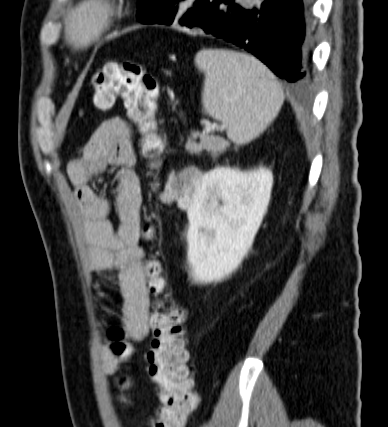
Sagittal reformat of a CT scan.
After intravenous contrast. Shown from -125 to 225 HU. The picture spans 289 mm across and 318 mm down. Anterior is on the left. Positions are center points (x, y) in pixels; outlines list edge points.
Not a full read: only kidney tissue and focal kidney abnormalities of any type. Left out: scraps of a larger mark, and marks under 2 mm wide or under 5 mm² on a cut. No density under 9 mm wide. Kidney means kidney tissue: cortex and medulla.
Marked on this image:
Left kidney tissue: outline (223, 167) (237, 168) (244, 172) (255, 170) (258, 168) (266, 168) (270, 171) (271, 174) (273, 185) (272, 199) (267, 207) (254, 242) (236, 270) (220, 280) (212, 283) (204, 283) (199, 282) (191, 277) (192, 270) (188, 264) (187, 256) (189, 221) (187, 218) (187, 213) (185, 210) (196, 204) (195, 196) (202, 194) (199, 194) (199, 191) (203, 189) (212, 188) (204, 188) (201, 186) (200, 181) (203, 172) (208, 173) (217, 168).
39 by 30 mm lesion of the left kidney, anterior part, outline (189, 167) (198, 168) (202, 172) (203, 176) (200, 182) (203, 187) (212, 189) (204, 189) (199, 192) (198, 192) (202, 195) (198, 195) (195, 197) (196, 205) (190, 209) (180, 208) (175, 200) (174, 200) (171, 203) (163, 203) (160, 197) (162, 192) (166, 190) (165, 184) (168, 182) (170, 175) (172, 173); average density 90 HU, lower than the kidney tissue beside it (about 150 HU).